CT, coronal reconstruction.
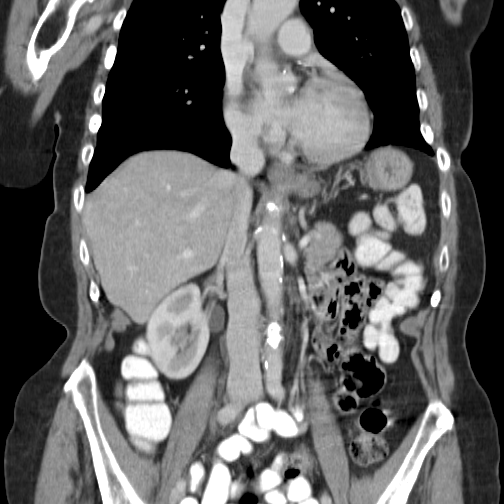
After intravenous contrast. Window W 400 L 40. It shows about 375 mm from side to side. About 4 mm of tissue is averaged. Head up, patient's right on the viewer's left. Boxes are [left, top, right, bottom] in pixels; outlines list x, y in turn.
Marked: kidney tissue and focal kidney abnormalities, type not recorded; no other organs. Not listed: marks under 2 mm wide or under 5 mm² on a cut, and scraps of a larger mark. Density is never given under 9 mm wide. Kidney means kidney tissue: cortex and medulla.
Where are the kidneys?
Right kidney tissue: outline [187, 285, 195, 285, 198, 287, 201, 311, 206, 315, 204, 319, 208, 325, 207, 330, 209, 339, 206, 350, 194, 371, 182, 380, 174, 380, 160, 371, 157, 366, 150, 349, 148, 338, 148, 324, 156, 309, 160, 307, 160, 304, 176, 290]. The left kidney is not seen on this cut.
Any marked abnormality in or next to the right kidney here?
No. No focal abnormality is marked in the right kidney on this image.
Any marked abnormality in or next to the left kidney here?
No.